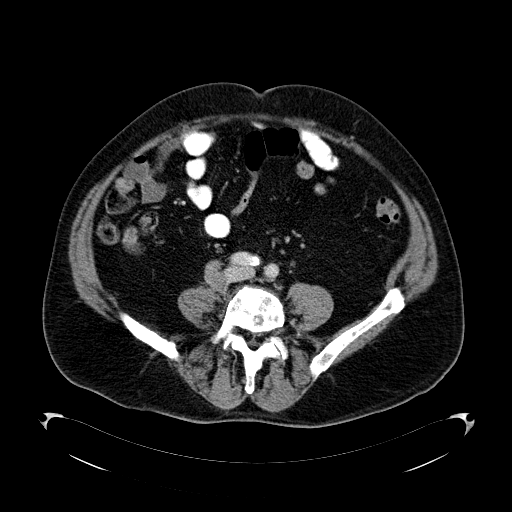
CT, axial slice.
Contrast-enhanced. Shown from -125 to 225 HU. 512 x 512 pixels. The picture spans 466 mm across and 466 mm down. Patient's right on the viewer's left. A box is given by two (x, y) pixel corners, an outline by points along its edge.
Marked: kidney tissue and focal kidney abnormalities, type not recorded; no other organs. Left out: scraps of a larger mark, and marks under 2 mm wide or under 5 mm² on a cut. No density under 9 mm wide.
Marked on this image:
This slice is about 6 cm below the level of the kidneys and shows no kidney.